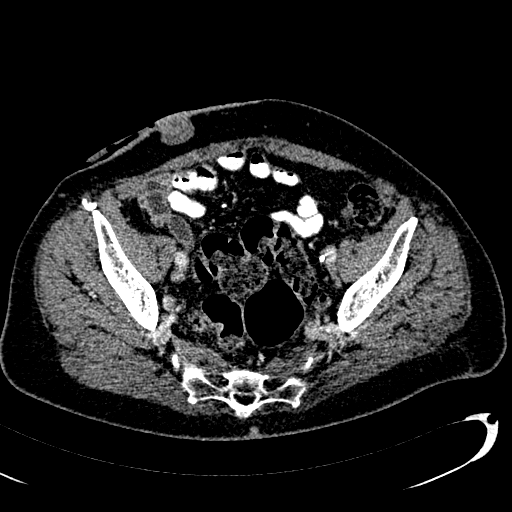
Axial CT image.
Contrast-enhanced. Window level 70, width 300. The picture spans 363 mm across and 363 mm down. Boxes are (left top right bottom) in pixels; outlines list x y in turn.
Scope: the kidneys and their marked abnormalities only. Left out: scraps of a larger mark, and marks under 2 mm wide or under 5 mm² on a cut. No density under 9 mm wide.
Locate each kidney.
The slice lies below the level of the kidneys, by roughly 8 cm; no kidney tissue is cut.
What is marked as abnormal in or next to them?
None.